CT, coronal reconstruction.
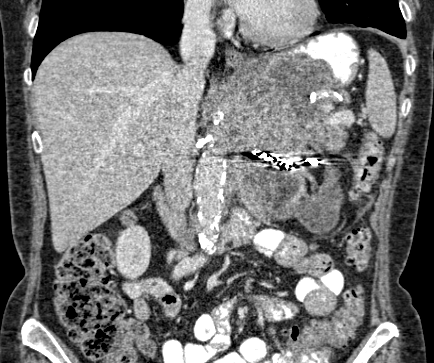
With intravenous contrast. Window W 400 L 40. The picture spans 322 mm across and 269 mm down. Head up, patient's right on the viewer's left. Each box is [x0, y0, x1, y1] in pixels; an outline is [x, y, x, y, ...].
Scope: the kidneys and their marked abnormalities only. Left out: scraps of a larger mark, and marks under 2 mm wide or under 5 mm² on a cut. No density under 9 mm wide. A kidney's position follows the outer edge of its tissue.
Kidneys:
Right kidney [114, 225, 153, 280]. The left kidney is not seen on this cut.
No abnormality is recorded in the right kidney on this cut.